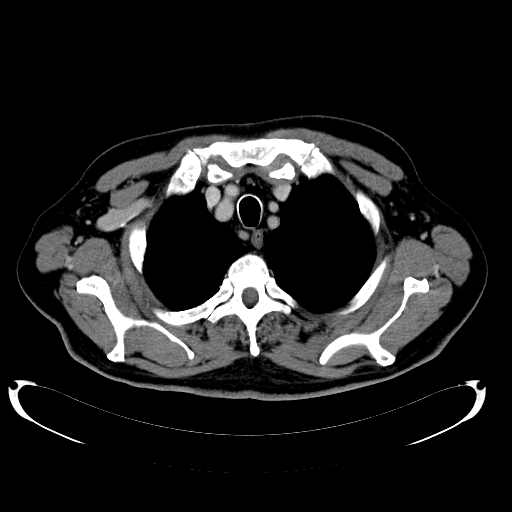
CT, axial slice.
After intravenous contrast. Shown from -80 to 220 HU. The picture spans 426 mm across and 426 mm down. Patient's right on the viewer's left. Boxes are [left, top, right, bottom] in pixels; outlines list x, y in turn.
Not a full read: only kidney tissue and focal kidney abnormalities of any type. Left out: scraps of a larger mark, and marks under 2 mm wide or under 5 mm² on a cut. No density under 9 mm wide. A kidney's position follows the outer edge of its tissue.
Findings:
This slice is roughly 24 cm above the level of the kidneys and shows no kidney.